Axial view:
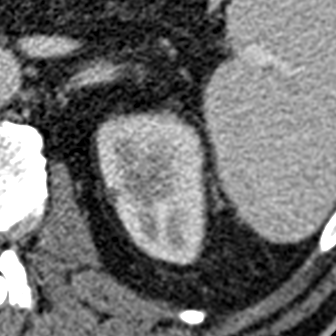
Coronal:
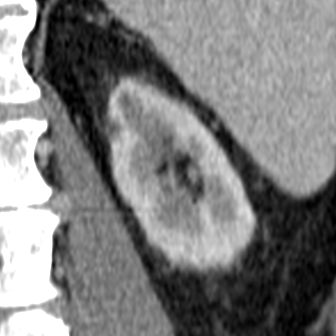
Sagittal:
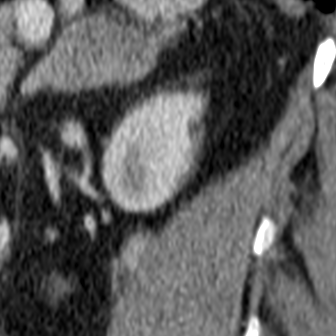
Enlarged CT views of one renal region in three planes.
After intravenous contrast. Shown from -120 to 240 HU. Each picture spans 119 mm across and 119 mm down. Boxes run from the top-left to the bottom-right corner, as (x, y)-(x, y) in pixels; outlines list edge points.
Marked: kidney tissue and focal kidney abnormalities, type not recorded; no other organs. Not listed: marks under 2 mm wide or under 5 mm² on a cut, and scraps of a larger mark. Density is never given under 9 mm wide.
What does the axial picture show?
The left renal parenchyma is at (94, 111)-(210, 268), cut through its upper third.
0.6 x 0.4 cm focal lesion of the left kidney, medial part, at (102, 185)-(119, 205).
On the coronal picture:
Left kidney (106, 74)-(258, 270).
- 0.6 x 0.4 cm focal lesion of the left kidney, medial upper third, at (103, 117)-(121, 138).
- Focal lesion of the left kidney, at (118, 93)-(130, 107); smaller than 5 mm in this plane.
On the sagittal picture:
Left kidney (99, 86)-(206, 216).
The left kidney has a focal lesion of 0.6 x 0.5 cm, posterior upper third, at (187, 117)-(204, 138).
Axial (102, 185)-(119, 205), coronal (103, 117)-(121, 138) and sagittal (187, 117)-(204, 138) show the same focal lesion: left kidney, medial upper third, 5 x 6 x 6 mm (transverse x AP x craniocaudal).